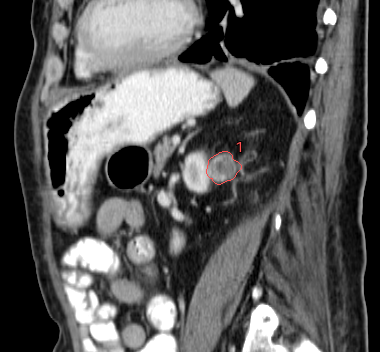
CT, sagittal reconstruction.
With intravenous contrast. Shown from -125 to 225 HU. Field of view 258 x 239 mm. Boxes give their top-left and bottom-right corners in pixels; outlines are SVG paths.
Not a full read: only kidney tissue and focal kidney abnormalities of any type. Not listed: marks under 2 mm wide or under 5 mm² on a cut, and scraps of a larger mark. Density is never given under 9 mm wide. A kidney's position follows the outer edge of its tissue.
Left kidney tissue: in two parts, x1=169 y1=232 x2=184 y2=253 and outline M193 154L200 155L205 159L208 165V173L211 177H213L214 183L213 185L209 190L204 192H195L190 188H187L184 180L185 179L184 175L185 163Z.
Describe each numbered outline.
1. Abnormality of the left kidney, posterior part, 22 x 19 mm, average density 60 HU, lower than the kidney tissue beside it (about 150 HU).